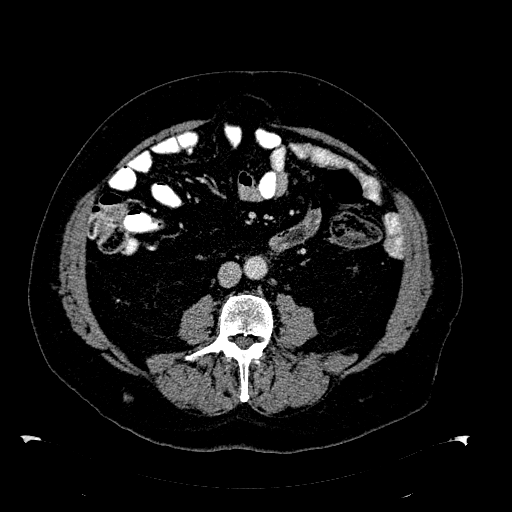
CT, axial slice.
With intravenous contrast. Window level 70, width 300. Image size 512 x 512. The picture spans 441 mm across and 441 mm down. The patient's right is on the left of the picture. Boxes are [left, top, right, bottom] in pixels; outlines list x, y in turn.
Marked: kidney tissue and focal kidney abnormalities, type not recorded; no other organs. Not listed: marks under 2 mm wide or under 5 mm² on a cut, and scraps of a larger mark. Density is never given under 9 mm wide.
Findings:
The slice lies below the level of the kidneys, by less than 3 cm; no kidney tissue is cut.